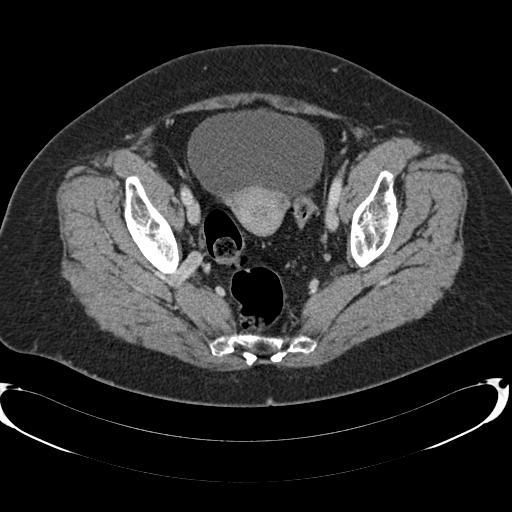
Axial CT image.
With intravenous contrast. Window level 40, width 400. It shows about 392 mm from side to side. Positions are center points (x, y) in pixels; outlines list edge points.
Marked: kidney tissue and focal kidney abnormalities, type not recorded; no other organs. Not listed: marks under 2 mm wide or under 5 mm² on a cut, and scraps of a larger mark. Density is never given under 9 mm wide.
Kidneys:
No kidney is on this slice, which lies roughly 12 cm below the level of the kidneys.